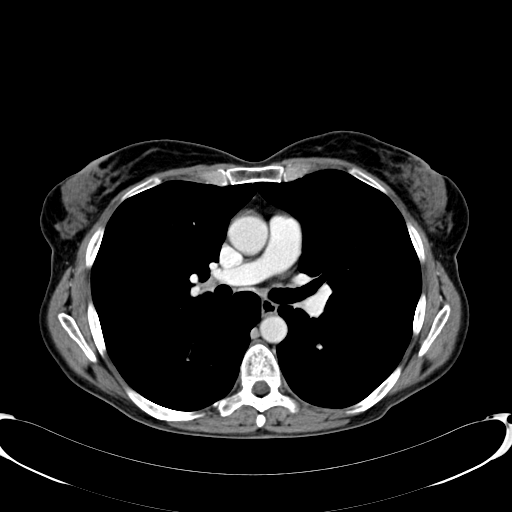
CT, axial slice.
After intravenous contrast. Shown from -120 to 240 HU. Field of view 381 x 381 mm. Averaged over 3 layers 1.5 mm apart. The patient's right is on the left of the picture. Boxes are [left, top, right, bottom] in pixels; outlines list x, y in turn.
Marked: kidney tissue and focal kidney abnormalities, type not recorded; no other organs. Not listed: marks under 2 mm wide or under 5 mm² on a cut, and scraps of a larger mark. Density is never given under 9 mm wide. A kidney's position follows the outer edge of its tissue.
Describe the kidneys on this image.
This slice is roughly 15 cm above the level of the kidneys and shows no kidney.